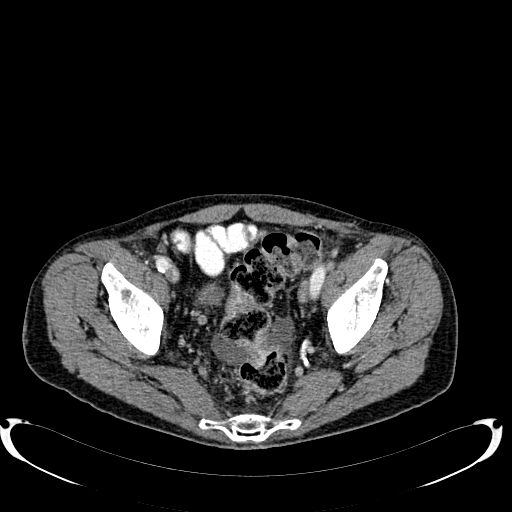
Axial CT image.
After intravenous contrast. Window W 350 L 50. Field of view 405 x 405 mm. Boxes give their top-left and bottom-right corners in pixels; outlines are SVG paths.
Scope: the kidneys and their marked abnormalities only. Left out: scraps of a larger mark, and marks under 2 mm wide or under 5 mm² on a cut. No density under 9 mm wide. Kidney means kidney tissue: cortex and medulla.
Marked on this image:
The slice lies below the level of the kidney, by about 11 cm; no kidney tissue is cut.